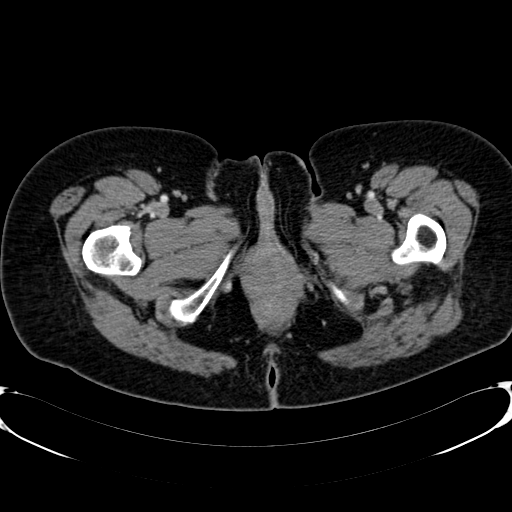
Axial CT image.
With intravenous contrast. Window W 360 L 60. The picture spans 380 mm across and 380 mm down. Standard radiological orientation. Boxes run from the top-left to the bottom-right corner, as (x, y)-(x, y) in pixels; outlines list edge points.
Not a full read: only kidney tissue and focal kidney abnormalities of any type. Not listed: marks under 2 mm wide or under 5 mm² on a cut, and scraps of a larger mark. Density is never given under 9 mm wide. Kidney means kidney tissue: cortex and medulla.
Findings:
No kidney is on this slice, which lies roughly 21 cm below the level of the kidney.